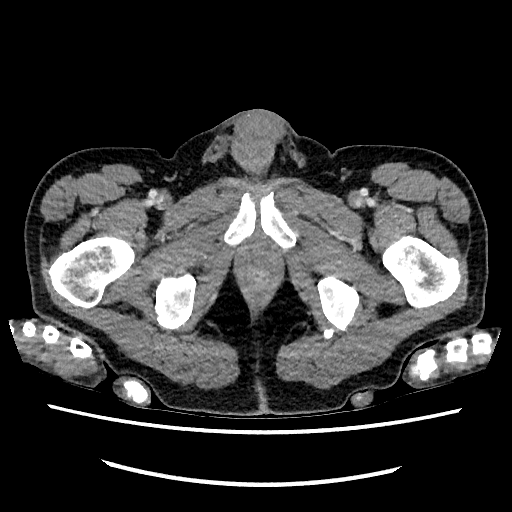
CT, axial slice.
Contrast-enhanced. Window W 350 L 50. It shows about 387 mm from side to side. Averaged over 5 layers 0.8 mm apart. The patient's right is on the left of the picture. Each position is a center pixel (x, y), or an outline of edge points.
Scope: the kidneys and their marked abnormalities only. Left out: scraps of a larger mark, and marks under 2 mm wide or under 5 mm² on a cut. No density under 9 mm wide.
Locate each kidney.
The slice lies below the level of the kidney, by roughly 22 cm; no kidney tissue is cut.
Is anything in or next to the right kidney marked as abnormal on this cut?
No.
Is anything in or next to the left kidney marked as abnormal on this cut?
No.